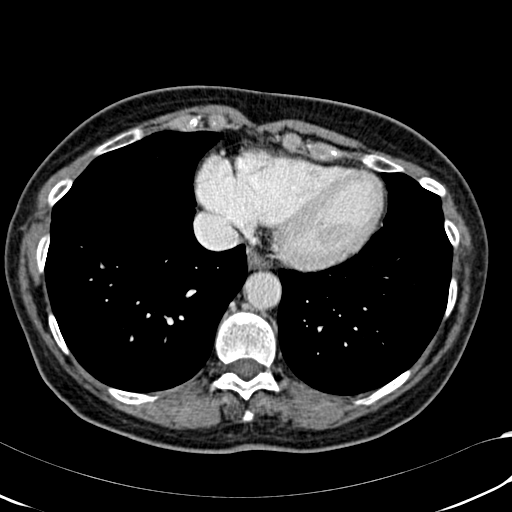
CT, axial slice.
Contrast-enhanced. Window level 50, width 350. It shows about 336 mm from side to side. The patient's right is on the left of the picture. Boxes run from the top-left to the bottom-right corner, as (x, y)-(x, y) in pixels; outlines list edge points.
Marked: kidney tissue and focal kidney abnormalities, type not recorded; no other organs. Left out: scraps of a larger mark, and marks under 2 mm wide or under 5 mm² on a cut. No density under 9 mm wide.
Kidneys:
No kidney is on this slice, which lies roughly 6 cm above the level of the kidneys.